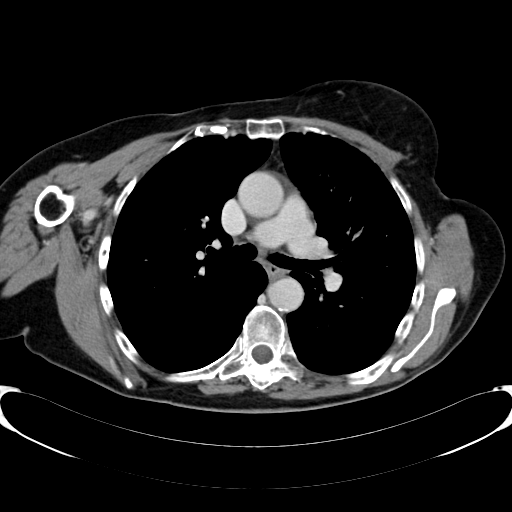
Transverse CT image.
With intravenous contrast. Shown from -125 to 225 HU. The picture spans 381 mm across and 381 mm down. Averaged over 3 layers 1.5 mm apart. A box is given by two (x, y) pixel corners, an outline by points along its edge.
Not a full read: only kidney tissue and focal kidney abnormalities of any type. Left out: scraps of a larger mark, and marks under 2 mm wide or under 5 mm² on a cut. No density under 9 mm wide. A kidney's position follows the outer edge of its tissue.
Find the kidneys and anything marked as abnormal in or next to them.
This slice is roughly 11 cm above the level of the kidneys and shows no kidney.